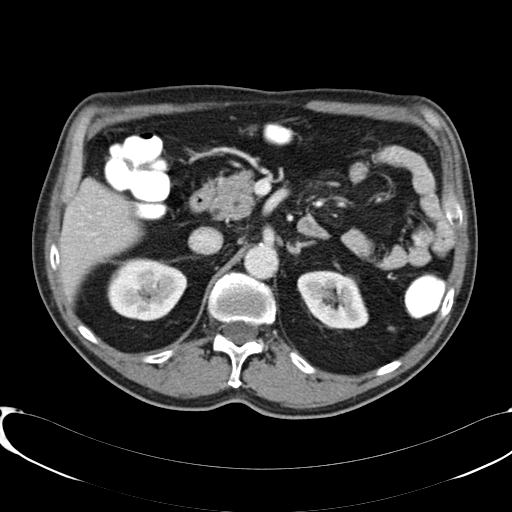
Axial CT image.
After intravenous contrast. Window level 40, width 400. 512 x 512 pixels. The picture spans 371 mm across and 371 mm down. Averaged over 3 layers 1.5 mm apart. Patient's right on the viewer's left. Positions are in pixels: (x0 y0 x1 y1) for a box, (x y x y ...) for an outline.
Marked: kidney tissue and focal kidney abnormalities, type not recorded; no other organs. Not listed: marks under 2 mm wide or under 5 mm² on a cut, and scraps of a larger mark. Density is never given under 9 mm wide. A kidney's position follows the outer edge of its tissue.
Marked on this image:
The right renal parenchyma is at (107 259 189 323), at the level of its upper third. Left kidney (295 269 369 330), at the level of its upper third.
No focal lesion is recorded in either kidney on this cut.